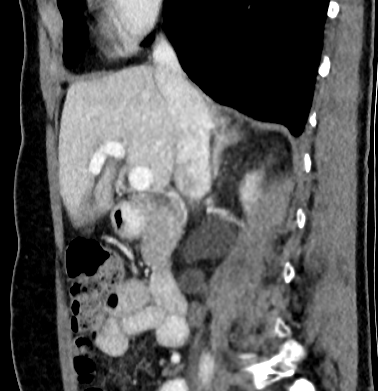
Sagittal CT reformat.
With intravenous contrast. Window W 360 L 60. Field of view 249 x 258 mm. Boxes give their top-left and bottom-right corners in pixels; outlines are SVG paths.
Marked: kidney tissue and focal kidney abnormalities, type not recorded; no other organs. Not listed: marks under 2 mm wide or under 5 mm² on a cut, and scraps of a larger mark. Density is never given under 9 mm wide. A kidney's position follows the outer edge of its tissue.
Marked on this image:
Right kidney tissue: outline M255 170L264 172V182L262 185L261 195L259 197L258 201L252 208H248L244 205L243 198L241 195V187L246 175L249 172Z.
No focal abnormality is marked in the right kidney on this image.